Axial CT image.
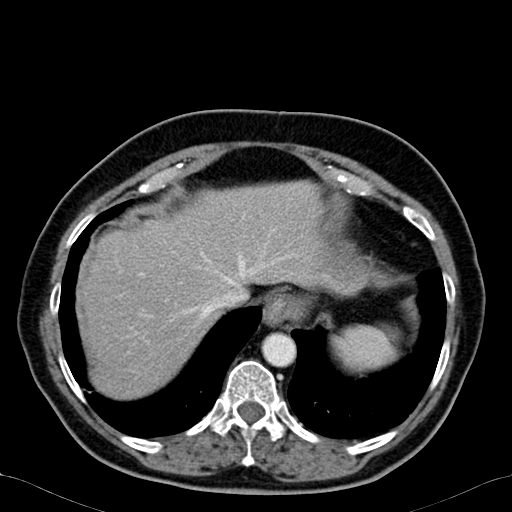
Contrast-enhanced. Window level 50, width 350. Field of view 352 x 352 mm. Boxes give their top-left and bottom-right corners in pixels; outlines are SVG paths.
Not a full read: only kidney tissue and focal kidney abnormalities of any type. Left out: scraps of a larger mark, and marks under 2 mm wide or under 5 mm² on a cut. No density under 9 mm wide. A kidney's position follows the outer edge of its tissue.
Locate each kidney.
No kidney is on this slice, which lies roughly 5 cm above the level of the kidney.
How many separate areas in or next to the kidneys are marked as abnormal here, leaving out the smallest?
None.